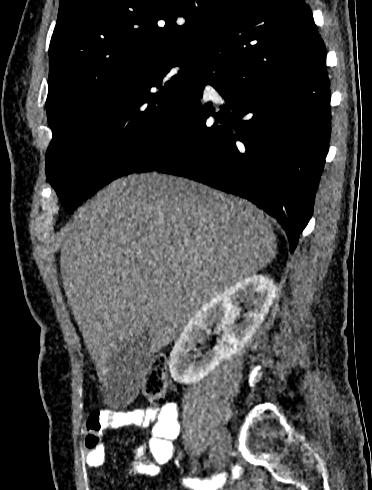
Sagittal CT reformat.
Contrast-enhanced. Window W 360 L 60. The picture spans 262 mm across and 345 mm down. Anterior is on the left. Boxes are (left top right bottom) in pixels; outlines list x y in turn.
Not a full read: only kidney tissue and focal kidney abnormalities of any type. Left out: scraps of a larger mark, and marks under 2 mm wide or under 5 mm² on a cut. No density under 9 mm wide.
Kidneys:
Right kidney tissue: (167 274 278 384).
The right kidney shows no marked focal abnormality here.